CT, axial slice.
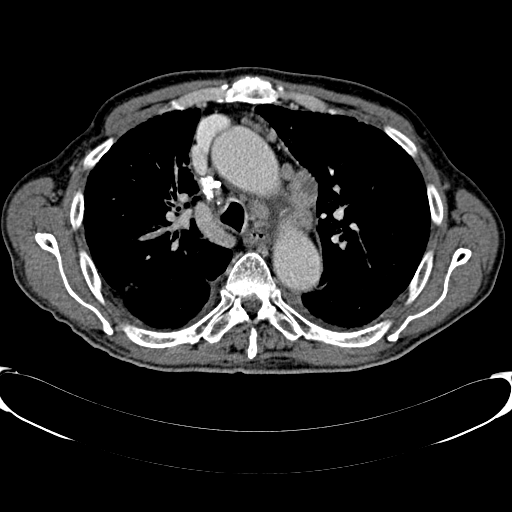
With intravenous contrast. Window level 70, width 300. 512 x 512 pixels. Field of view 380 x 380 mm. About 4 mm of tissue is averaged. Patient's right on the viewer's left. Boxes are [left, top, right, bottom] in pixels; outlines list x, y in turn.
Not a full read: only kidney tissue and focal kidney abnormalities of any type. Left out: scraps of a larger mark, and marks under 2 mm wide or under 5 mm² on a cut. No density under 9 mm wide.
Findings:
The slice lies above the level of the kidneys, by roughly 18 cm; no kidney tissue is cut.